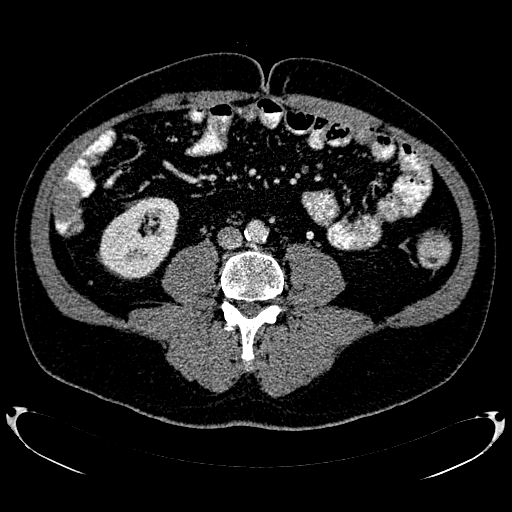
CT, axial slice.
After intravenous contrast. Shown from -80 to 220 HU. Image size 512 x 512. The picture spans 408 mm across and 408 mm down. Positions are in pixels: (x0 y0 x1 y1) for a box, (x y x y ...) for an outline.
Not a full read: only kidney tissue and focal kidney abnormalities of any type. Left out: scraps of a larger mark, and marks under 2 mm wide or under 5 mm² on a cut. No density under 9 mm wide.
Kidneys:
Right kidney tissue: outline (147 198 164 198 173 202 173 204 177 207 179 211 179 217 177 222 176 236 173 239 171 248 169 249 166 257 159 263 159 265 151 274 144 277 124 277 119 275 117 272 109 269 105 265 102 256 100 255 100 246 102 245 103 233 115 218 122 215 137 202 146 200). No left kidney on this image.
The right kidney shows no marked lesion here.